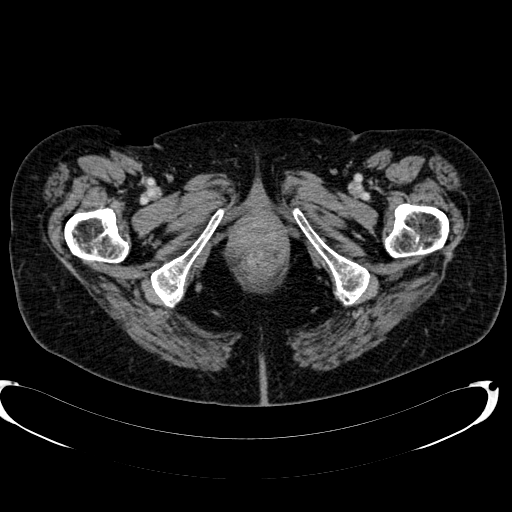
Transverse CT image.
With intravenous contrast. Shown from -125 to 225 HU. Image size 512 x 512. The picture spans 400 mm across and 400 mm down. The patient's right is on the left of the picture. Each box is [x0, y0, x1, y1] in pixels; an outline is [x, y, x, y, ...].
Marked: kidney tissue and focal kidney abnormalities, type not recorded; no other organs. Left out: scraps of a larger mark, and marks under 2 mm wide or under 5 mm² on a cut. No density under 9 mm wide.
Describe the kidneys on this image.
No kidney is on this slice, which lies roughly 18 cm below the level of the kidneys.